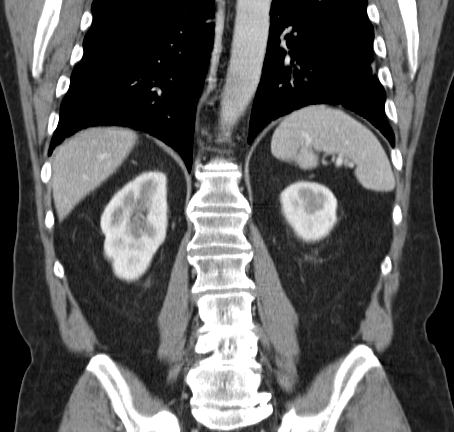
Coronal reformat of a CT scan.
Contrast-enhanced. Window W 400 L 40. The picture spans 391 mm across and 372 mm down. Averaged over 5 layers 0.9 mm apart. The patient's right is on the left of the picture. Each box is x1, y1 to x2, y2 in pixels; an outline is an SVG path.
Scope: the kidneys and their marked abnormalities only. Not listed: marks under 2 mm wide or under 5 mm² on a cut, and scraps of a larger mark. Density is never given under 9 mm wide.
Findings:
Right kidney x1=99 y1=168 x2=169 y2=282. Left kidney x1=279 y1=178 x2=339 y2=242.
No focal abnormality is marked in either kidney on this image.